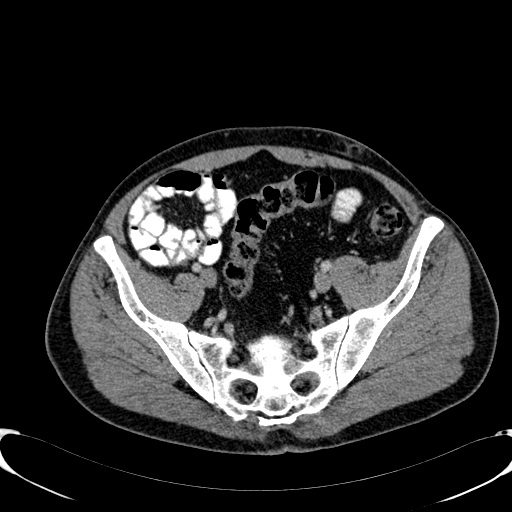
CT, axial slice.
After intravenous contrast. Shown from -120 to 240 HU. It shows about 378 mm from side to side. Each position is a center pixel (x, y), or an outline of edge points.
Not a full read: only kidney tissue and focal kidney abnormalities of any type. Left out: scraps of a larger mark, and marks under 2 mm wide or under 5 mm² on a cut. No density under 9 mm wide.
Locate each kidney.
This slice is about 8 cm below the level of the kidney and shows no kidney.
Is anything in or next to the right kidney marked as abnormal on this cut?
No.
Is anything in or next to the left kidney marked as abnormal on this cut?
No.